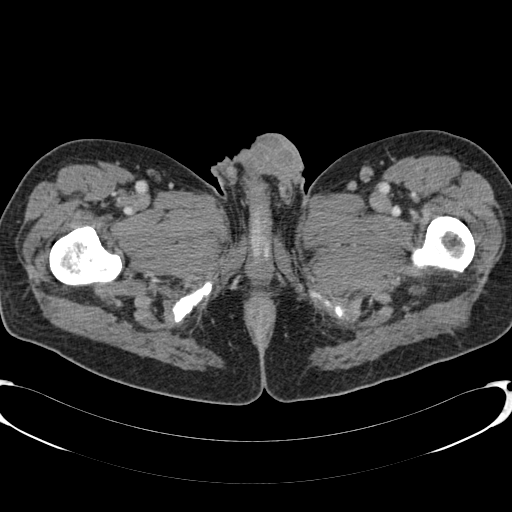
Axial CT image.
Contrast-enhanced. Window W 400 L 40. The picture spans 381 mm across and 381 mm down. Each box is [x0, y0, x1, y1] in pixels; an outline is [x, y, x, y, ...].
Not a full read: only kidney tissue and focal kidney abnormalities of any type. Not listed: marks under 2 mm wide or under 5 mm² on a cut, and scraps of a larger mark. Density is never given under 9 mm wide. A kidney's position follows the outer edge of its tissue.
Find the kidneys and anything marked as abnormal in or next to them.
The slice lies below the level of the kidneys, by about 26 cm; no kidney tissue is cut.